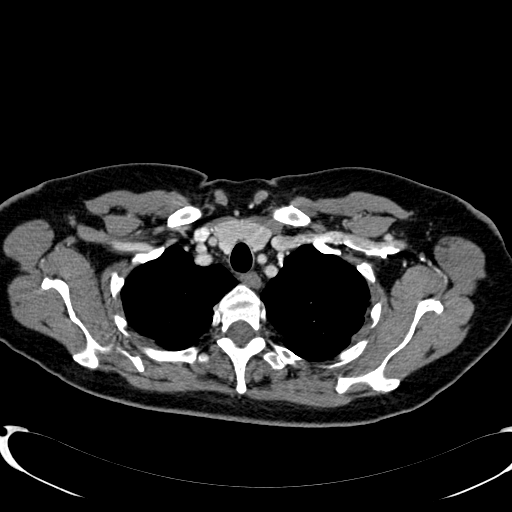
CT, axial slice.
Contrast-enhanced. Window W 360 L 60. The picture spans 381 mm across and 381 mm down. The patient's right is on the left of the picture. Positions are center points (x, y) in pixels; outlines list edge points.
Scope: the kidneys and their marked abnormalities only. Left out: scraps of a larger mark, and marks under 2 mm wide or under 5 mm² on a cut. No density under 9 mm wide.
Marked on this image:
No kidney is on this slice, which lies roughly 23 cm above the level of the kidneys.